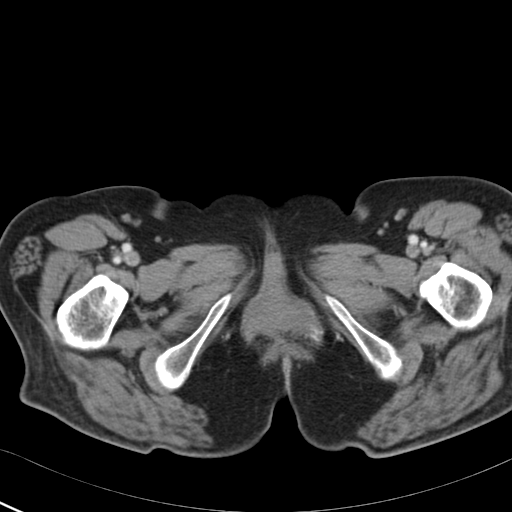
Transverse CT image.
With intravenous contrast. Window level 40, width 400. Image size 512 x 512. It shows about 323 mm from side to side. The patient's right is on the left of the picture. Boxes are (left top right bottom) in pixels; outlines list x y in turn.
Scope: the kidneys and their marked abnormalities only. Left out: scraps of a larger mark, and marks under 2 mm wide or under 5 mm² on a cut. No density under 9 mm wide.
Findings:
This slice is about 21 cm below the level of the kidneys and shows no kidney.